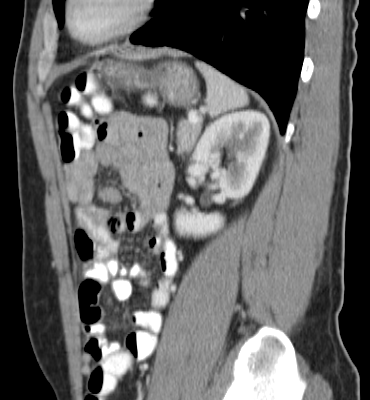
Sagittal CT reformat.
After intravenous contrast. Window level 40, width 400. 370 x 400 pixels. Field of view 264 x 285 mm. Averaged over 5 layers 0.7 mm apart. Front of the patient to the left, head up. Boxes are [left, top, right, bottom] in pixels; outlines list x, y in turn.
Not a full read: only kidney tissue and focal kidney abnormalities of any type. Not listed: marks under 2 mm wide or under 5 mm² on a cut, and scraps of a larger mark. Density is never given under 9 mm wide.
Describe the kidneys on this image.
Left kidney tissue: in two parts, outline [180, 211, 189, 212, 196, 215, 205, 215, 211, 212, 217, 212, 220, 213, 224, 217, 224, 220, 222, 222, 221, 227, 216, 230, 214, 233, 206, 236, 202, 236, 199, 238, 193, 236, 184, 236, 177, 233, 176, 229, 176, 216, 177, 213] and outline [246, 110, 260, 111, 267, 116, 270, 125, 268, 146, 266, 155, 251, 191, 242, 200, 231, 200, 219, 192, 218, 186, 211, 178, 212, 168, 205, 164, 199, 164, 193, 166, 192, 157, 201, 137, 211, 124, 213, 124, 216, 120, 228, 114].
No focal abnormality is recorded in the left kidney on this cut.